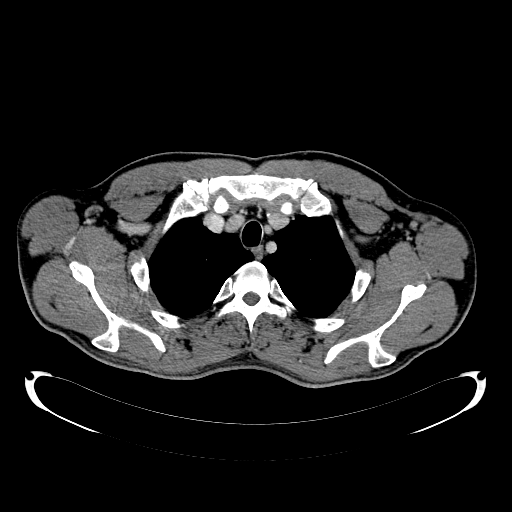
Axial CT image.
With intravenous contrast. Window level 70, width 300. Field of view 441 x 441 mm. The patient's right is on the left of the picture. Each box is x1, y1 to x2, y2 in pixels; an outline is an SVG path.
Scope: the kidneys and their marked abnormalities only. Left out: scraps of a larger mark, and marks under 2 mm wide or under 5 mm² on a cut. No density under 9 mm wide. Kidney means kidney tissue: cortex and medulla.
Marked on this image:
The slice lies above the level of the kidneys, by about 26 cm; no kidney tissue is cut.